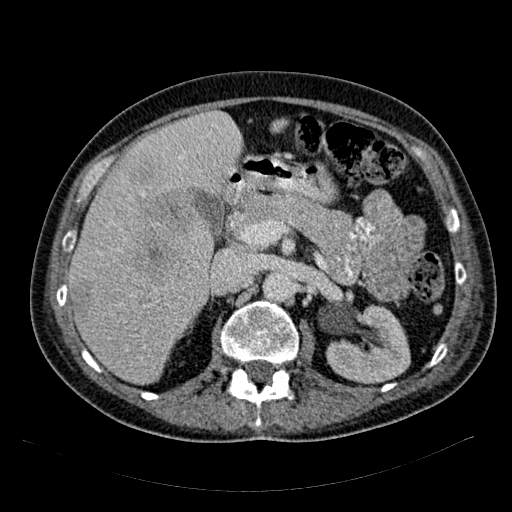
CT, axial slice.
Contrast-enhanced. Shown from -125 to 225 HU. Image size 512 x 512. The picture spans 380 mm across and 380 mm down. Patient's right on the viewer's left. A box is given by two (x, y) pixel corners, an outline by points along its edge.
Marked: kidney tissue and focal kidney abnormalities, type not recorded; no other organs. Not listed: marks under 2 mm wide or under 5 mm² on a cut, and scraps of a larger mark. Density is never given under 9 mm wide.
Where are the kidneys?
This cut lies at the very end of the right kidney. Left kidney tissue: outline (369, 306) (379, 306) (390, 311) (396, 316) (397, 320) (402, 327) (402, 330) (408, 343) (408, 347) (410, 349) (411, 364) (402, 374) (385, 382) (355, 382) (355, 380) (345, 378) (332, 368) (326, 357) (326, 348) (333, 341) (347, 341) (357, 346) (364, 354) (375, 350) (377, 348) (381, 340) (379, 333) (375, 329) (367, 326) (364, 323) (365, 310), cut through its mid portion.
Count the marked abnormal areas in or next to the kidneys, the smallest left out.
None.
The left kidney shows no marked focal lesion here.